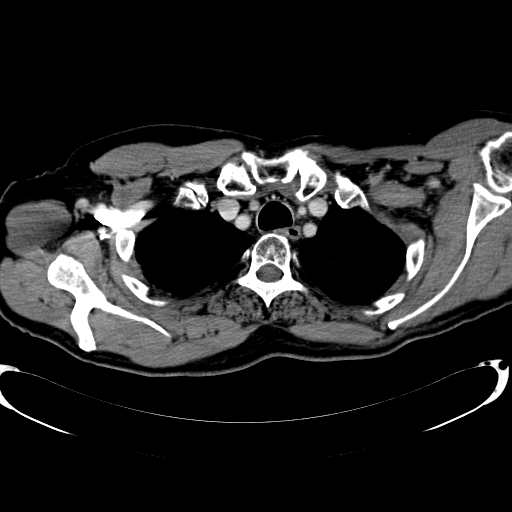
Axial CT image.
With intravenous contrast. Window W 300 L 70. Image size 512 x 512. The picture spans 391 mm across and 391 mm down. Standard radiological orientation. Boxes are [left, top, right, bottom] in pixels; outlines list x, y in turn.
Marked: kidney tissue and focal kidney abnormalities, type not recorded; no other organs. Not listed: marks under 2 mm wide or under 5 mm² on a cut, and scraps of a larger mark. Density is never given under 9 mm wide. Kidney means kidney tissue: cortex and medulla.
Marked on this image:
No kidney is on this slice, which lies about 26 cm above the level of the kidneys.